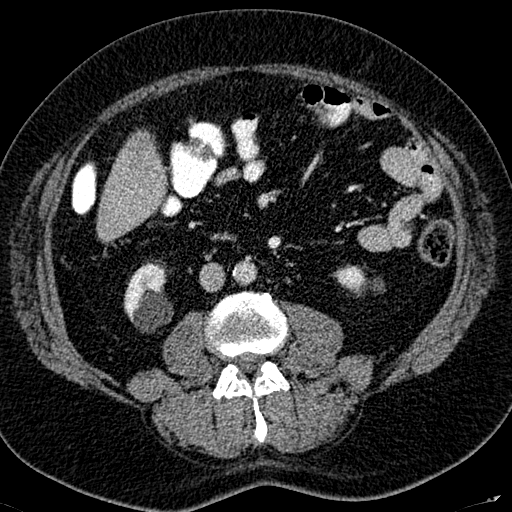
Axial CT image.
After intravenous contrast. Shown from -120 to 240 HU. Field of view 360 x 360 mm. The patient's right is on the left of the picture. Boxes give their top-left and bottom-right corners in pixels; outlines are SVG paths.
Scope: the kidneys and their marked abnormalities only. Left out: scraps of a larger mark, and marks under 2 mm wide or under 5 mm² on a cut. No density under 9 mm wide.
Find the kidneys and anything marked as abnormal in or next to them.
Right kidney tissue: outline M150 264L160 266L163 271L164 275V284L162 286L163 293L162 294L157 291L149 288L147 289L143 293L139 302V307L133 313L132 318L128 315L125 308V299L130 288V282L133 276L140 268Z, cut through its lower pole. Left kidney x1=334 y1=264 x2=369 y2=296, at the level of its lower pole.
Focal abnormality of the right kidney, posterior part, 32 x 30 mm, at x1=131 y1=287 x2=175 y2=335; average density 10 HU, near water density, lower than the kidney tissue beside it (about 165 HU). 11 x 9 mm focal abnormality of the left kidney, lateral part, at x1=372 y1=277 x2=385 y2=293.
Impression: two marked focal abnormalities on this image, the largest 32 x 30 mm on the right.